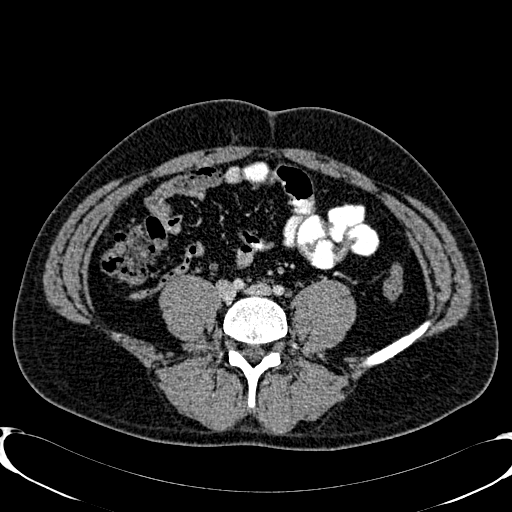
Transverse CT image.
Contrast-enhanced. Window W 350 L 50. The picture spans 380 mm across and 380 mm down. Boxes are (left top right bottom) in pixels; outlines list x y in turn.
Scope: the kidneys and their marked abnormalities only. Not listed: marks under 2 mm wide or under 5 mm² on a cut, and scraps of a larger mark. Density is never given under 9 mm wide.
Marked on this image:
This slice is about 7 cm below the level of the kidneys and shows no kidney.